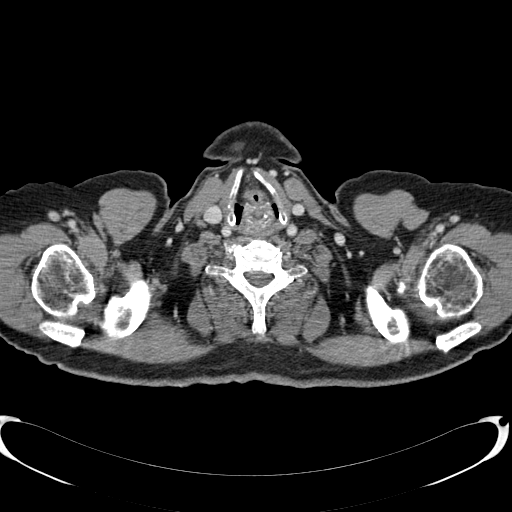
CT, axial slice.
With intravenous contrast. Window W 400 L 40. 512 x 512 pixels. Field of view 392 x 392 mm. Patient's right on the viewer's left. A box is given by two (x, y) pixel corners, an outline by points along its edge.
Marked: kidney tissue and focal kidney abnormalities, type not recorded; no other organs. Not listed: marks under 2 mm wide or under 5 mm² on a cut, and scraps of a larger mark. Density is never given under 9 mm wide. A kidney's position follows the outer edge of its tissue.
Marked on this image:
The slice lies above the level of the kidneys, by roughly 29 cm; no kidney tissue is cut.